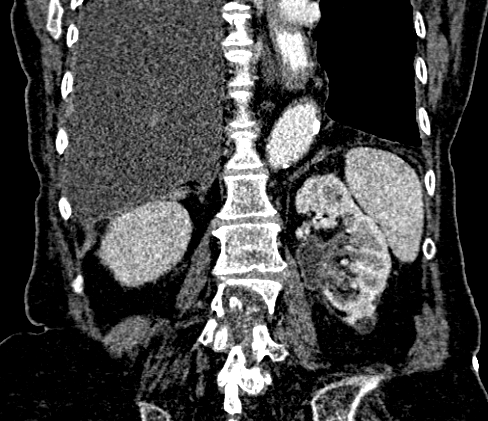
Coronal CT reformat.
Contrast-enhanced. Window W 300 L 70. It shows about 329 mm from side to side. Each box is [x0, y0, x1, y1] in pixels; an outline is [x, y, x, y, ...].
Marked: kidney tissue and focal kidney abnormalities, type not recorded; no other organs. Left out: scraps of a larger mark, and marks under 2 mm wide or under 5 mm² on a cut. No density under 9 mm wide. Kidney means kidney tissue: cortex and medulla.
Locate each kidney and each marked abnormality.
There is no right kidney. Left kidney tissue: outline [326, 175, 333, 175, 343, 183, 353, 201, 381, 231, 384, 238, 387, 241, 387, 250, 389, 252, 392, 262, 390, 273, 387, 279, 387, 285, 375, 303, 373, 316, 363, 316, 360, 320, 360, 323, 352, 324, 347, 322, 346, 313, 338, 310, 324, 296, 326, 291, 330, 291, 336, 293, 340, 297, 351, 297, 358, 292, 358, 291, 347, 278, 347, 276, 343, 273, 343, 270, 350, 264, 350, 252, 355, 248, 349, 244, 347, 239, 350, 236, 347, 229, 341, 224, 339, 220, 331, 221, 322, 213, 316, 213, 311, 210, 306, 213, 301, 213, 297, 209, 297, 195, 300, 192, 300, 190, 304, 187, 307, 180].
[{"finding": "focal lesion", "kidney": "left", "notes": "under 5 mm on this cut", "location": "[336, 194, 343, 200]"},
{"finding": "focal lesion", "kidney": "left", "site": "lower pole", "size": "17 by 12 mm", "density": "attenuation near -5 HU, darker than the nearby kidney tissue (about 135 HU)", "location": "[352, 315, 377, 336]"}]